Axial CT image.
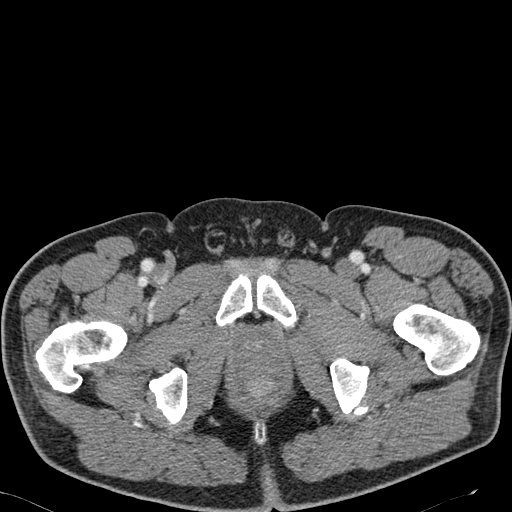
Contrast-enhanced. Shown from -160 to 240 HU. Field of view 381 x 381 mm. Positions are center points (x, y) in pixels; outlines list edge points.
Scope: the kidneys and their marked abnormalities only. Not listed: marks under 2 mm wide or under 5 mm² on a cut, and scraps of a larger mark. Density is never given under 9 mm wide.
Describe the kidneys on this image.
The slice lies below the level of the kidneys, by about 23 cm; no kidney tissue is cut.